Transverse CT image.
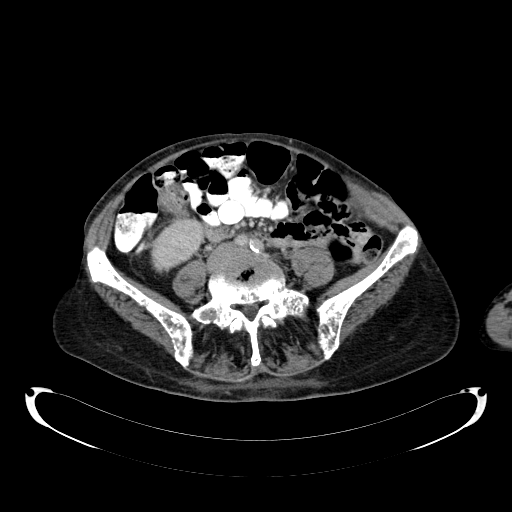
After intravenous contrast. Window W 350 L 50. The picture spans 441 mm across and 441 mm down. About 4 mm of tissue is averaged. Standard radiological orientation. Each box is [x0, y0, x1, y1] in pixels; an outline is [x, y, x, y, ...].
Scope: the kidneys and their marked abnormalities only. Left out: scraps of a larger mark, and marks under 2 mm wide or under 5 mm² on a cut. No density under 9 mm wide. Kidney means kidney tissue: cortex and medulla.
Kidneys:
Right kidney [149, 217, 206, 273]. No left kidney on this image.
No abnormality is recorded in the right kidney on this cut.